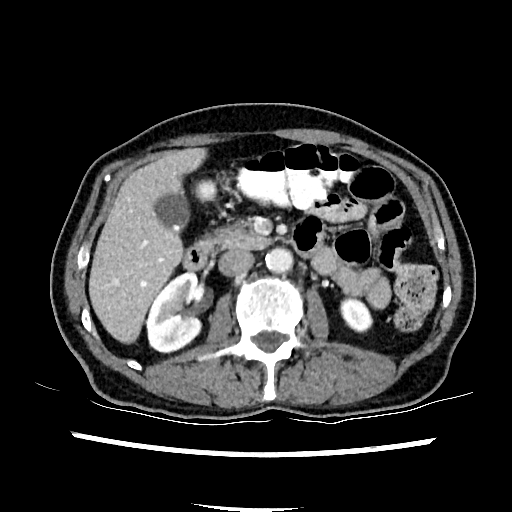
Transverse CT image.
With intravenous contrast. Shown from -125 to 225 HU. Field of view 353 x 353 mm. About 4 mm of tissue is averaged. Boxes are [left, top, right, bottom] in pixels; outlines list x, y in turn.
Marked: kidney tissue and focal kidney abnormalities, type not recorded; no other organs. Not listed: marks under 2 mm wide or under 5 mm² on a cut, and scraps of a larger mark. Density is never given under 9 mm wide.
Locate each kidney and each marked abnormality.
Right kidney tissue: [145, 271, 202, 355], at the level of its interpolar region. Left kidney tissue: [339, 297, 373, 333], cut through its lower pole.
No focal abnormality is marked in either kidney on this image.